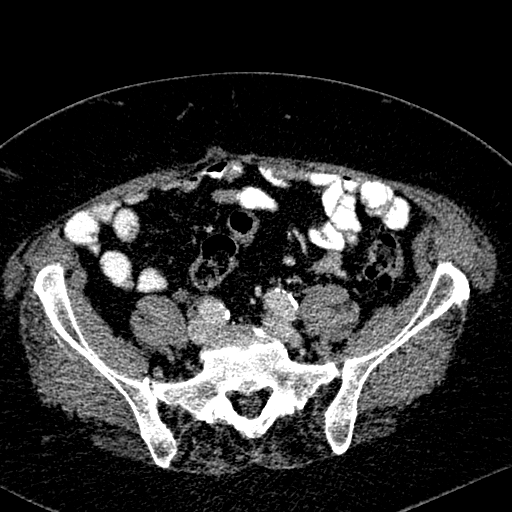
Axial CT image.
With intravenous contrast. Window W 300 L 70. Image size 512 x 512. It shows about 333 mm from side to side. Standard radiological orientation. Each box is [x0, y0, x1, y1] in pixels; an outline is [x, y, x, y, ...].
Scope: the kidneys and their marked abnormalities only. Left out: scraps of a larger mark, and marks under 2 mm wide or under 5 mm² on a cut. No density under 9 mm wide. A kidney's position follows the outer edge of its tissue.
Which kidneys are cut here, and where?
No kidney is on this slice, which lies about 6 cm below the level of the kidneys.
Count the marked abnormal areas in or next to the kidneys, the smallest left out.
None.